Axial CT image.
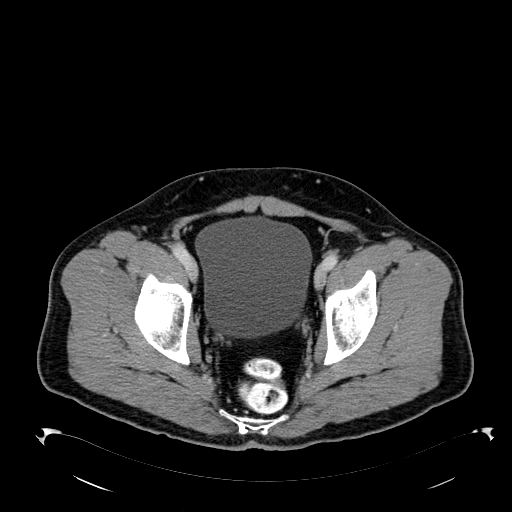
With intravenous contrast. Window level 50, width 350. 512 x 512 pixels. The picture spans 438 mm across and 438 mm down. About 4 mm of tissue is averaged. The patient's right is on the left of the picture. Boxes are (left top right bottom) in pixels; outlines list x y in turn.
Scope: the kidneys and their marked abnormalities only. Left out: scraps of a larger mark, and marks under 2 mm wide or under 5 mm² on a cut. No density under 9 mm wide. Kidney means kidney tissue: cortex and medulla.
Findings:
The slice lies below the level of the kidneys, by roughly 13 cm; no kidney tissue is cut.